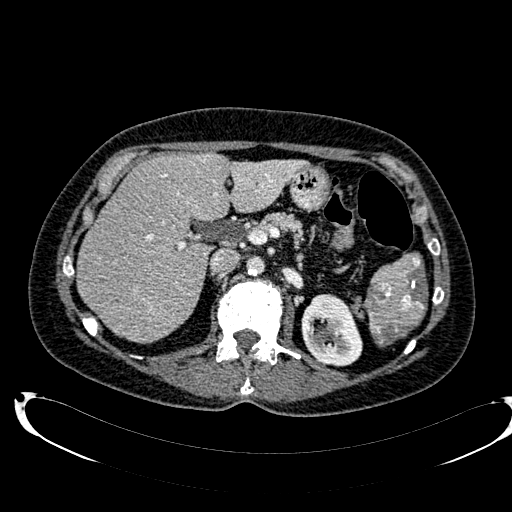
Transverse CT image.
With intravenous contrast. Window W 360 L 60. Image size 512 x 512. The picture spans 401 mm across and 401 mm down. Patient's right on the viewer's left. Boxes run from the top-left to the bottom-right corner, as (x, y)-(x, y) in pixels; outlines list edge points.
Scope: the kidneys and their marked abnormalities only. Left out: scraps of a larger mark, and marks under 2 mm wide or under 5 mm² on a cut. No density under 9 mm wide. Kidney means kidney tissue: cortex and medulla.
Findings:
No right kidney on this image. Left kidney tissue: (300, 294)-(363, 368).
No focal abnormality is marked in the left kidney on this image.